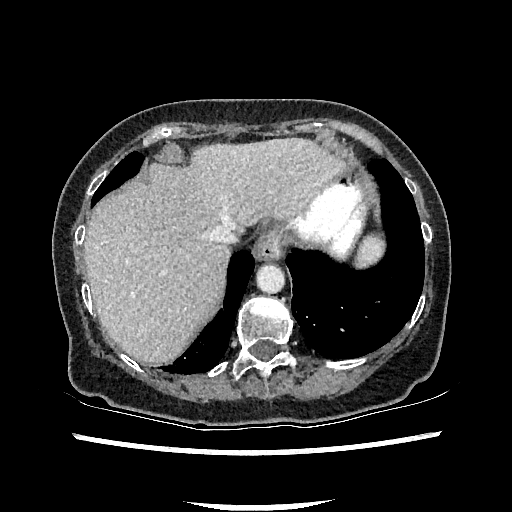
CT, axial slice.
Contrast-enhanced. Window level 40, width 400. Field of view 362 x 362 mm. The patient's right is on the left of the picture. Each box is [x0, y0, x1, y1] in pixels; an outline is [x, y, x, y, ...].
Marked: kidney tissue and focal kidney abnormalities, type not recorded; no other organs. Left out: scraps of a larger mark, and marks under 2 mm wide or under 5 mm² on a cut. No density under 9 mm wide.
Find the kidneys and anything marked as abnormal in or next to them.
No kidney is on this slice, which lies roughly 4 cm above the level of the kidneys.